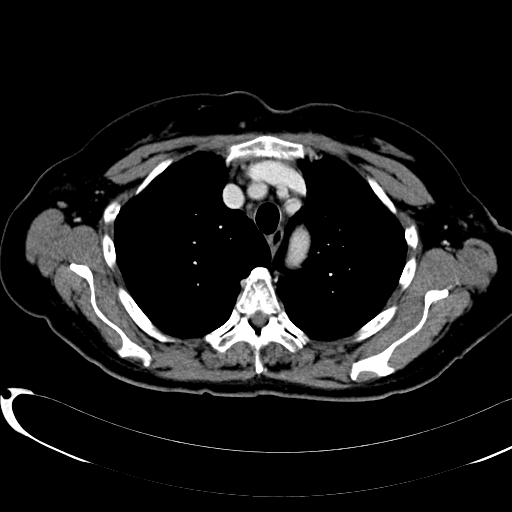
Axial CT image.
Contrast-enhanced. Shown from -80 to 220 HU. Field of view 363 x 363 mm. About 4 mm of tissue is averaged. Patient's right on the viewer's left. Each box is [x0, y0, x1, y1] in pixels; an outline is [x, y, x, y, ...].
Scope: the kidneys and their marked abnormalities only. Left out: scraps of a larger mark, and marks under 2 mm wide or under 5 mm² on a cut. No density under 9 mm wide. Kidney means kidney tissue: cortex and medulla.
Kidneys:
This slice is about 20 cm above the level of the kidneys and shows no kidney.